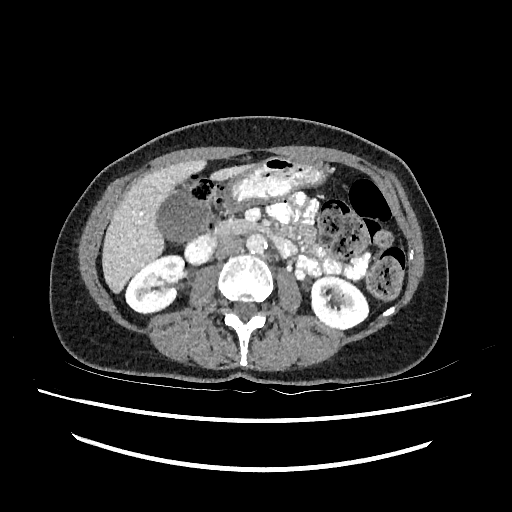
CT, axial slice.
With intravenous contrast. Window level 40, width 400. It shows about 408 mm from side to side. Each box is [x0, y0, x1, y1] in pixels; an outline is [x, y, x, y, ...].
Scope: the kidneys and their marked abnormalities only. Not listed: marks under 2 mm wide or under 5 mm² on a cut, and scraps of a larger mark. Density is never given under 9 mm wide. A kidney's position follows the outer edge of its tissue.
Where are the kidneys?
Right kidney tissue: [123, 253, 187, 316]. Left kidney [310, 275, 371, 332], at the level of its lower pole.
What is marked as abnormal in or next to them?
No lesion is recorded in either kidney on this cut.